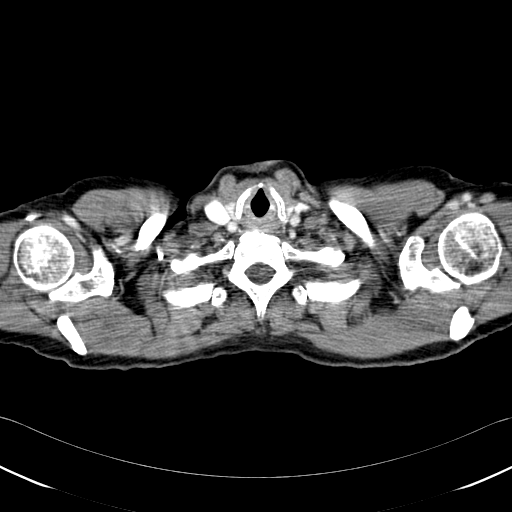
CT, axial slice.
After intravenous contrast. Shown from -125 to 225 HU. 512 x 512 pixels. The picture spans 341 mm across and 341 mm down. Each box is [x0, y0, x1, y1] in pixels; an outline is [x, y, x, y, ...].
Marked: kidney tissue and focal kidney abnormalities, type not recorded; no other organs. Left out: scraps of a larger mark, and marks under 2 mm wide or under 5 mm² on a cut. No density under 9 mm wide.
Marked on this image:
This slice is about 23 cm above the level of the kidneys and shows no kidney.